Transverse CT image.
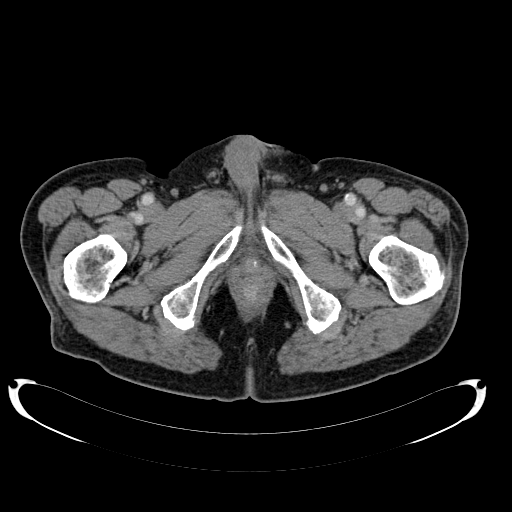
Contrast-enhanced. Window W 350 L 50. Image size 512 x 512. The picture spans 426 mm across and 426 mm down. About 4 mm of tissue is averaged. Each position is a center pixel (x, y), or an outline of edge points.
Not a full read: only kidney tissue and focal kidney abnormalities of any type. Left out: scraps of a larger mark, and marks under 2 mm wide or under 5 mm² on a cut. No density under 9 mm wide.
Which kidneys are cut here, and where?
This slice is about 21 cm below the level of the kidneys and shows no kidney.
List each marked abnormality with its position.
None.